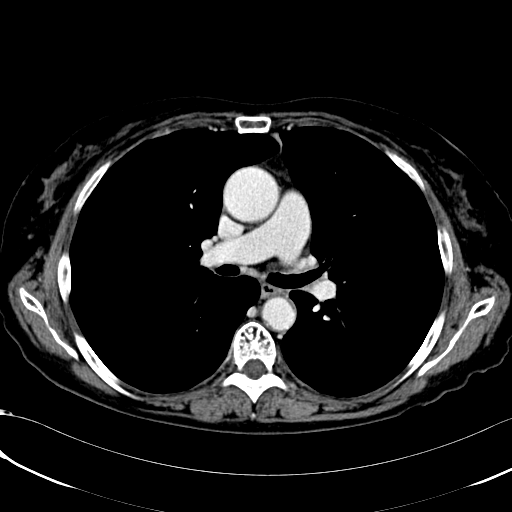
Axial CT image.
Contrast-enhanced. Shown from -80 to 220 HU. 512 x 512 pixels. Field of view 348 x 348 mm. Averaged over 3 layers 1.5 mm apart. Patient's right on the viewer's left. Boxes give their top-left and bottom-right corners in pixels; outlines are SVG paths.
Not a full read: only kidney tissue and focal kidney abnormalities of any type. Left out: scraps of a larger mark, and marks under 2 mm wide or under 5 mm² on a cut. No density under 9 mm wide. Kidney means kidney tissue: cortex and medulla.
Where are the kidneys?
The slice lies above the level of the kidneys, by roughly 15 cm; no kidney tissue is cut.
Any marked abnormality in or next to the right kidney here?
No.
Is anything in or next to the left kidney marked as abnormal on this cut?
No.